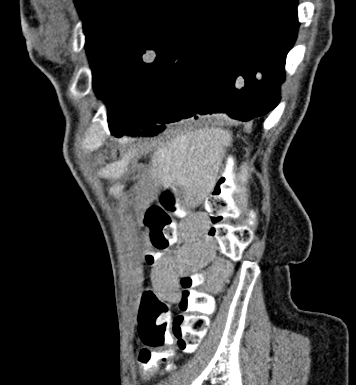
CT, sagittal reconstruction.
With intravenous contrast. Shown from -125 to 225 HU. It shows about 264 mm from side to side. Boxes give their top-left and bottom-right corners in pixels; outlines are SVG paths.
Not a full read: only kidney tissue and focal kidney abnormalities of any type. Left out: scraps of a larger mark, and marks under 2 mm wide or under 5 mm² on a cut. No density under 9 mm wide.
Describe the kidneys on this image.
Left kidney tissue: x1=234 y1=163 x2=251 y2=210.
The left kidney shows no marked lesion here.